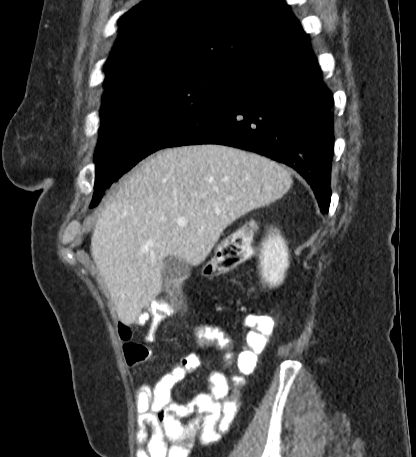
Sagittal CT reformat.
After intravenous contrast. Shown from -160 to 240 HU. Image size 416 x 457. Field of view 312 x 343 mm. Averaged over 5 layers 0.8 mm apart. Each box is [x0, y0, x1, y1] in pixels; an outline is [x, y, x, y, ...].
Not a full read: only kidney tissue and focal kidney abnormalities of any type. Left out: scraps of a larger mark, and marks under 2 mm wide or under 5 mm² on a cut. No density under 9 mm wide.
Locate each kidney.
Right kidney [256, 227, 292, 288].
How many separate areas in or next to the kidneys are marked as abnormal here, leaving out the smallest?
None.
No focal abnormality is marked in the right kidney on this image.